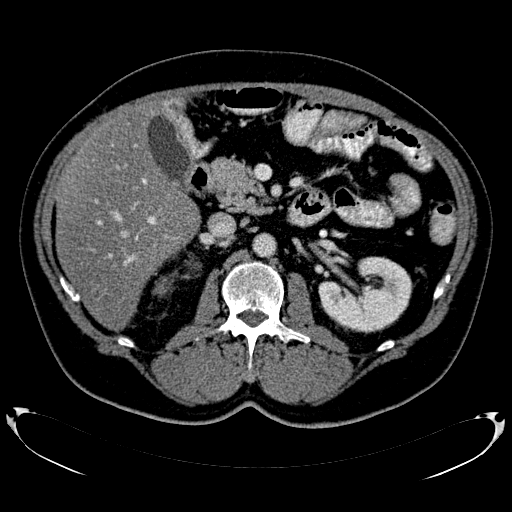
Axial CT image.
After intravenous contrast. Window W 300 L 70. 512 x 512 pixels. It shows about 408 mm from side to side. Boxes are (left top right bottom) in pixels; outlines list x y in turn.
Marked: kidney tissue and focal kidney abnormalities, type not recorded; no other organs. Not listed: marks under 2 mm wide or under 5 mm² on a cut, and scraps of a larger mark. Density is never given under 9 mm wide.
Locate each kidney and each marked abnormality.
The right kidney ends at about this level. The left renal parenchyma is at (316 255 414 335); the slice crosses its middle third.
The left kidney shows no marked abnormality here.